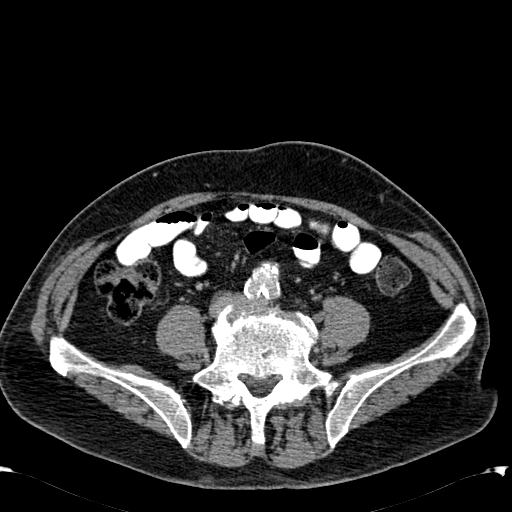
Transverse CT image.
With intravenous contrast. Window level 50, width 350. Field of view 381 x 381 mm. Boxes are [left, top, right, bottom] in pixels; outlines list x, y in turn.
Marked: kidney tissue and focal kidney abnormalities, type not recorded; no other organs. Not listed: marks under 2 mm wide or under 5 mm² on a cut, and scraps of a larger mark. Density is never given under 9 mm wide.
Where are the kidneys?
The slice lies below the level of the kidneys, by roughly 5 cm; no kidney tissue is cut.
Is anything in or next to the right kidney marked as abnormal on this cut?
No.
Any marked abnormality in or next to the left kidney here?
No.